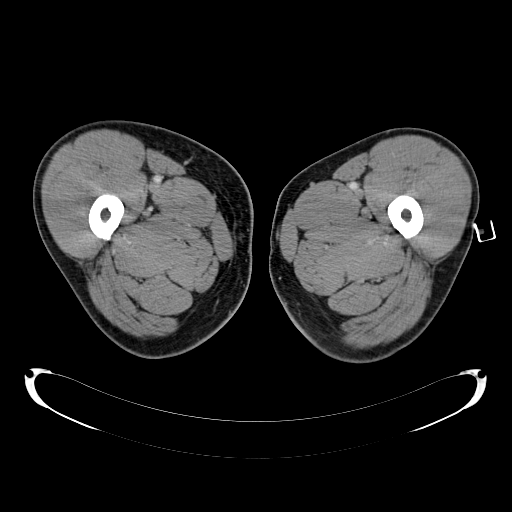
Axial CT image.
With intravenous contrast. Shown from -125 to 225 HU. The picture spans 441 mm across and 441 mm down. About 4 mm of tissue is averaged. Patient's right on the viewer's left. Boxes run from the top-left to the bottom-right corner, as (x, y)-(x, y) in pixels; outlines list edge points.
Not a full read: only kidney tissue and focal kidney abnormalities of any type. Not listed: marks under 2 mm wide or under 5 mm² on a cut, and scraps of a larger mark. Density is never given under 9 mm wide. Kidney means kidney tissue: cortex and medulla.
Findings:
No kidney is on this slice, which lies roughly 27 cm below the level of the kidneys.